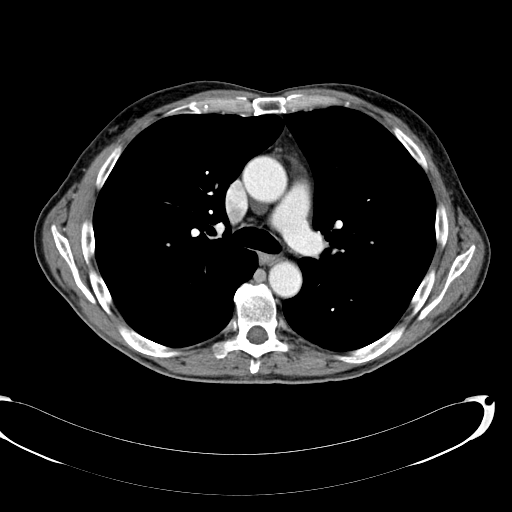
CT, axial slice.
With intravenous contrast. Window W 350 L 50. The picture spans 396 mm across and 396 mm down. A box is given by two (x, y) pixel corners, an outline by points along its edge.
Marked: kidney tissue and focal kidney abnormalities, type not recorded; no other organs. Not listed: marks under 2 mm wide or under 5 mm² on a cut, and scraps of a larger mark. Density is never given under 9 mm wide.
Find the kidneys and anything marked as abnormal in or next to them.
The slice lies above the level of the kidney, by roughly 15 cm; no kidney tissue is cut.